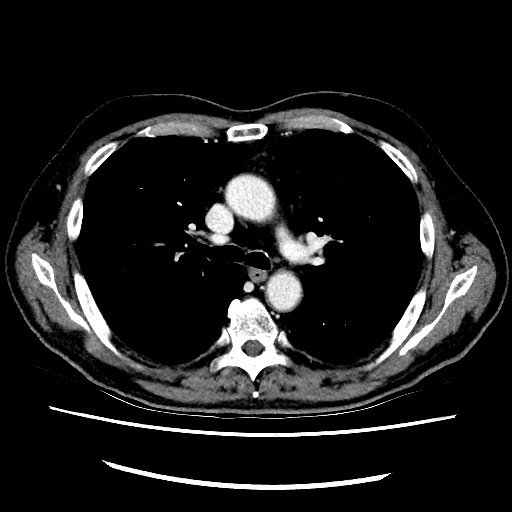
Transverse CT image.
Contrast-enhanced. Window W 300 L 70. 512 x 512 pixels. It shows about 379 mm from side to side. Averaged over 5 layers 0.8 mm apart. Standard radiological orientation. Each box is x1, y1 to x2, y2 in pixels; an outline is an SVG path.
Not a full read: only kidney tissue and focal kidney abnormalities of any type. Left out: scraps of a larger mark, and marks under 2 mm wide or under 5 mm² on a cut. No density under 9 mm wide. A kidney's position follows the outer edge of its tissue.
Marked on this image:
The slice lies above the level of the kidneys, by about 18 cm; no kidney tissue is cut.